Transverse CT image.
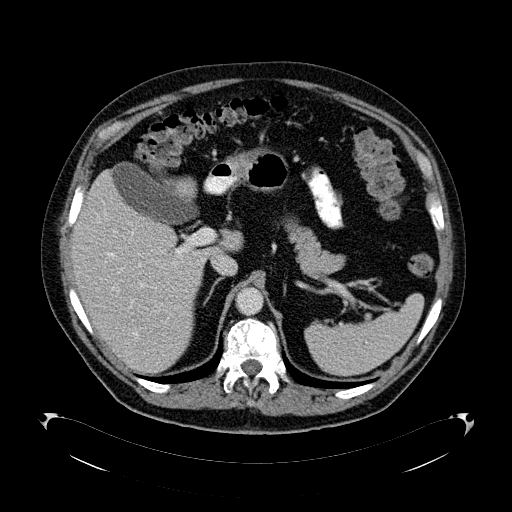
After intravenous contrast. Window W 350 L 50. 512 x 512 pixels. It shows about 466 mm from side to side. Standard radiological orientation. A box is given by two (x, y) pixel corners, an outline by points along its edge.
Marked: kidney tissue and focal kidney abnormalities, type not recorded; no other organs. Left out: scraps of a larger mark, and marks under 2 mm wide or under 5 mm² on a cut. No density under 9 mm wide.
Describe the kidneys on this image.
The slice lies above the level of the kidneys, by about 3 cm; no kidney tissue is cut.